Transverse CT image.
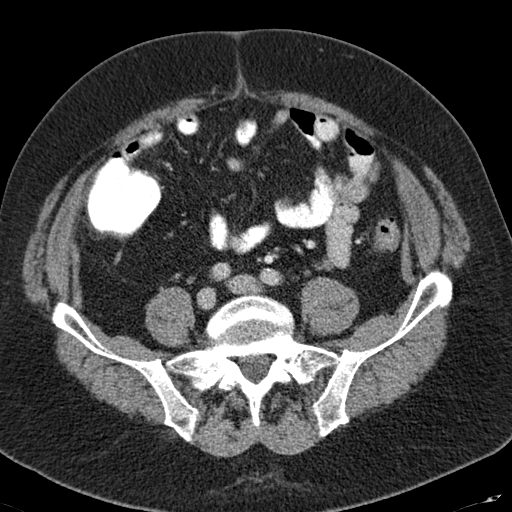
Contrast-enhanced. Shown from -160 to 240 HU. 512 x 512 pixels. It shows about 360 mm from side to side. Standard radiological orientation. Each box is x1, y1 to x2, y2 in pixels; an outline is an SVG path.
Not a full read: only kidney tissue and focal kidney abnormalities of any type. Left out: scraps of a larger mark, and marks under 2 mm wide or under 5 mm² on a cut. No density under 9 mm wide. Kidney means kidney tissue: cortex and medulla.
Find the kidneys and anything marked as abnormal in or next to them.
No kidney is on this slice, which lies about 6 cm below the level of the kidneys.